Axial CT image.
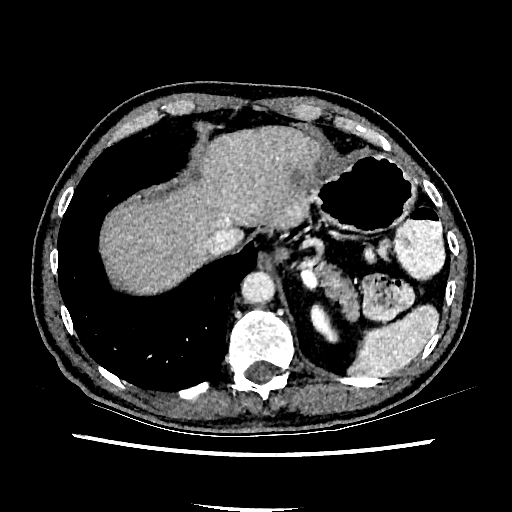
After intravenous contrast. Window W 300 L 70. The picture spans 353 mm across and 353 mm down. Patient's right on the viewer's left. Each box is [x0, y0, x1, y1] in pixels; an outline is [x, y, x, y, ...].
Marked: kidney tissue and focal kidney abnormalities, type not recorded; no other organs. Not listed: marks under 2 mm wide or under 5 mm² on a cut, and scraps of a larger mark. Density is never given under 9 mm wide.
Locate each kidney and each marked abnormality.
No right kidney on this image. Left kidney [308, 303, 341, 344]; the slice crosses its upper pole.
No focal abnormality is marked in the left kidney on this image.